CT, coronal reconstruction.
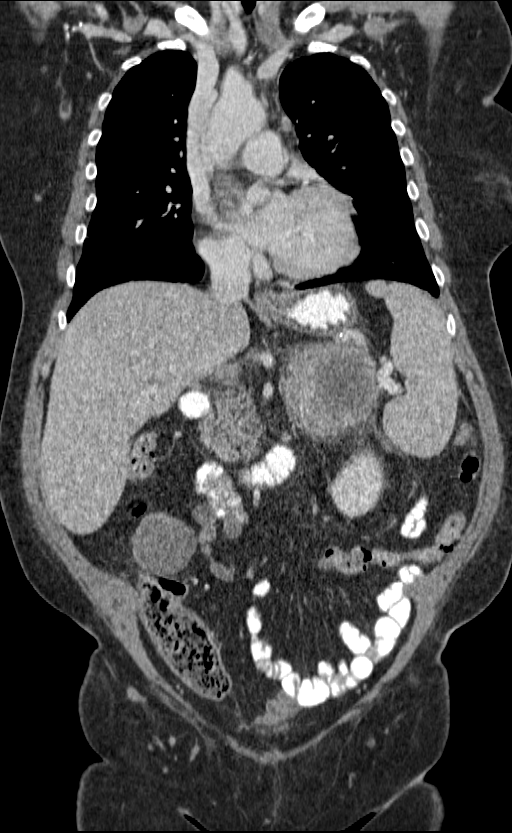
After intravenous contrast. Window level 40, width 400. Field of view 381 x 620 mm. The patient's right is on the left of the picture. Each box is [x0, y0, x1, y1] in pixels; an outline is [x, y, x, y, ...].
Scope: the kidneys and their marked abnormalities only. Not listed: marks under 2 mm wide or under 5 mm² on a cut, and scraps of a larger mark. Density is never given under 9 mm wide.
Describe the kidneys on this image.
No right kidney on this image. Left kidney tissue: [328, 456, 384, 520].
| Finding and side | Description | Size on this cut | Attenuation | Position |
|---|---|---|---|---|
| mass next to the left kidney | more likely arising from the adrenal gland than from the kidney | 74 x 64 mm | about 45 HU inside | outline [328, 341, 332, 341, 334, 343, 343, 343, 345, 345, 353, 347, 368, 361, 370, 365, 374, 389, 373, 399, 367, 412, 367, 415, 363, 421, 356, 427, 352, 427, 348, 433, 345, 433, 340, 436, 339, 437, 341, 439, 322, 439, 315, 431, 312, 431, 307, 427, 299, 419, 298, 414, 288, 395, 292, 379, 296, 373, 295, 371, 299, 365, 298, 361, 301, 353, 314, 343, 326, 343] |
| lesion, left kidney | only its edge is cut here | - | - | [325, 485, 332, 493] |